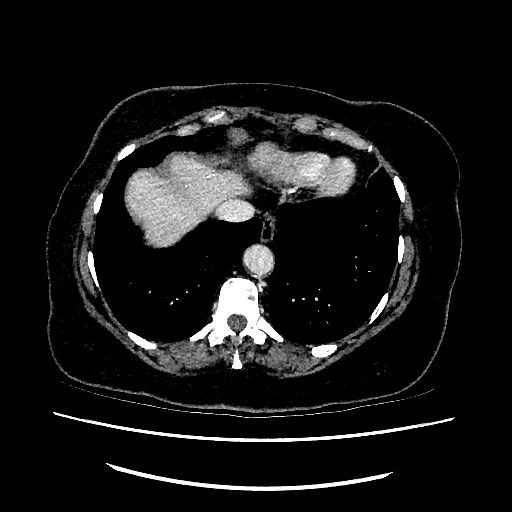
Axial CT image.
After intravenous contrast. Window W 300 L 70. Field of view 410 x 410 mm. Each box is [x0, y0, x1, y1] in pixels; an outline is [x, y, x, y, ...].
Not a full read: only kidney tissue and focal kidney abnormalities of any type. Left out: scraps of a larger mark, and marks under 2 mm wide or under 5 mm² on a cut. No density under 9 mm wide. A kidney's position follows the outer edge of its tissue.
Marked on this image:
The slice lies above the level of the kidneys, by roughly 5 cm; no kidney tissue is cut.